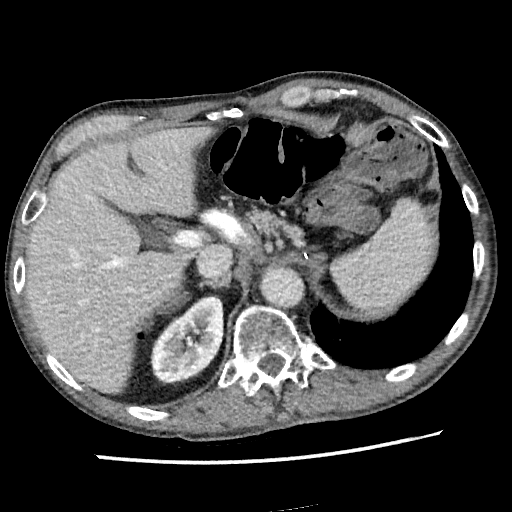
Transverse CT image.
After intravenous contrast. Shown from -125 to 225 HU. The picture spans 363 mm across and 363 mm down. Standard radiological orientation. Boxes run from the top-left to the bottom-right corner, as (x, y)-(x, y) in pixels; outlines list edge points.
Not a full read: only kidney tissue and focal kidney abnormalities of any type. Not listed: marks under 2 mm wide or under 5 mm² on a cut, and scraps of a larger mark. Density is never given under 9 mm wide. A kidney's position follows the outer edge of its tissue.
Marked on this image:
Right kidney (150, 295)-(226, 384); the slice crosses its upper pole. No left kidney on this image.
No focal abnormality is recorded in the right kidney on this cut.